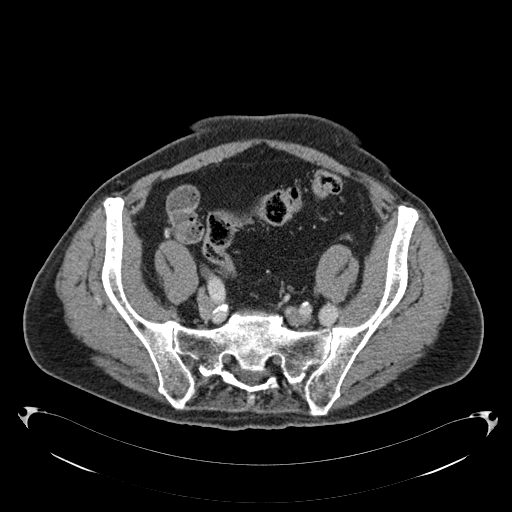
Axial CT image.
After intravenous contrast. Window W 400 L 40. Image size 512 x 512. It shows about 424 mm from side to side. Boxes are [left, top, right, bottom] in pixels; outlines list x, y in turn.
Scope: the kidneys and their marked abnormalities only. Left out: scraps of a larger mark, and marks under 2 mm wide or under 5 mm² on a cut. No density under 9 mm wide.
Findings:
No kidney is on this slice, which lies about 9 cm below the level of the kidney.